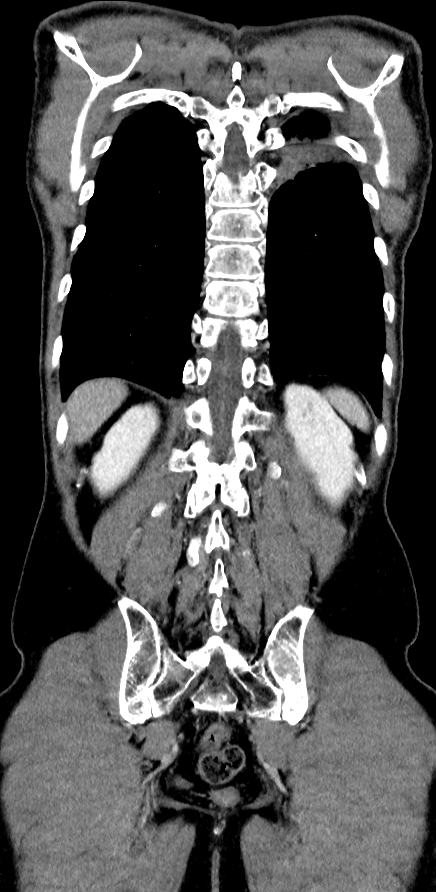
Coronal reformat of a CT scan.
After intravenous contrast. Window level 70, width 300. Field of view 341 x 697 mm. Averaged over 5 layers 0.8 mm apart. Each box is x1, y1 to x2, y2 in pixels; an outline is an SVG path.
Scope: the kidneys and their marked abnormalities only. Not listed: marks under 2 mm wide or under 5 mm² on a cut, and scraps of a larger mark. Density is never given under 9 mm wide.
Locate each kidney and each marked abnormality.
Right kidney tissue: x1=89 y1=404 x2=160 y2=497. Left kidney tissue: x1=283 y1=383 x2=357 y2=505.
No focal abnormality is marked in either kidney on this image.